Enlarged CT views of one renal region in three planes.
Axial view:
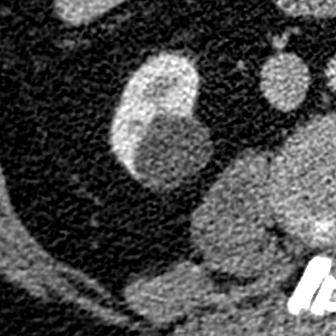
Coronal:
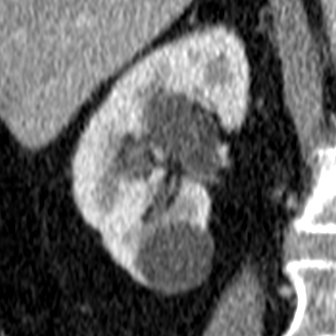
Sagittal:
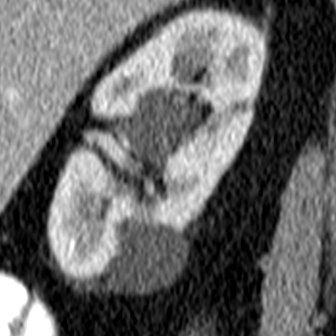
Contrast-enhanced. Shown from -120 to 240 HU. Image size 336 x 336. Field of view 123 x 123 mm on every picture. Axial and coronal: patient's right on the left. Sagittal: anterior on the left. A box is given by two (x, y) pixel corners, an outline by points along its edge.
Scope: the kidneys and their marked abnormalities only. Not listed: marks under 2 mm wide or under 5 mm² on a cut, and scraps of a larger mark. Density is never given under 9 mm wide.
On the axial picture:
Right kidney tissue: outline (161, 55) (180, 55) (182, 57) (186, 57) (190, 61) (194, 69) (194, 73) (198, 77) (198, 94) (194, 100) (194, 112) (188, 116) (171, 116) (167, 114) (158, 115) (146, 129) (146, 133) (142, 137) (142, 141) (136, 149) (134, 169) (131, 170) (117, 155) (117, 151) (113, 147) (113, 141) (111, 139) (113, 119) (117, 115) (119, 107) (123, 102) (125, 88) (130, 79) (147, 62); the slice crosses its lower pole.
Lesion of the right kidney, posterior part, 31 mm, at (132, 112)-(215, 192); attenuation near 10 HU, close to water in density, hypodense to the adjacent parenchyma (160 HU).
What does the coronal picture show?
Right kidney tissue: in two parts, outline (213, 27) (223, 27) (234, 32) (243, 46) (248, 67) (247, 104) (244, 118) (236, 128) (228, 129) (221, 121) (219, 115) (200, 96) (197, 94) (183, 94) (174, 99) (153, 106) (145, 119) (143, 128) (140, 132) (132, 135) (125, 141) (119, 157) (120, 168) (134, 177) (143, 178) (150, 189) (149, 202) (143, 212) (143, 217) (147, 222) (141, 234) (136, 259) (137, 267) (145, 282) (137, 282) (132, 274) (124, 272) (117, 259) (92, 229) (79, 210) (76, 197) (73, 193) (73, 159) (80, 139) (92, 116) (98, 110) (117, 81) (132, 65) (139, 62) (143, 57) (160, 46) (175, 41) (186, 35) and outline (188, 180) (199, 181) (206, 189) (207, 194) (210, 197) (211, 211) (207, 222) (207, 232) (202, 231) (188, 220) (170, 218) (175, 204) (175, 198) (178, 189).
- 30 mm lesion of the right kidney, medial lower pole, at (134, 217)-(217, 296).
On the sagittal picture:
Right kidney tissue: in two parts, outline (90, 140) (93, 142) (94, 149) (104, 165) (110, 179) (110, 187) (103, 201) (104, 209) (105, 210) (110, 203) (115, 200) (124, 202) (128, 209) (126, 218) (117, 228) (118, 245) (116, 255) (110, 259) (107, 265) (107, 272) (102, 275) (106, 278) (106, 284) (110, 287) (109, 290) (88, 290) (83, 286) (75, 285) (65, 277) (59, 268) (53, 252) (51, 240) (48, 235) (49, 212) (54, 201) (55, 192) (60, 184) (62, 173) (74, 152) (78, 148) (85, 146) and outline (206, 6) (214, 6) (223, 10) (232, 11) (261, 31) (265, 41) (266, 62) (263, 66) (262, 83) (257, 91) (255, 101) (235, 100) (231, 103) (230, 107) (234, 112) (240, 113) (251, 111) (253, 113) (253, 120) (249, 125) (247, 137) (229, 169) (219, 180) (214, 191) (195, 219) (188, 225) (189, 238) (186, 239) (181, 232) (167, 224) (159, 224) (153, 220) (147, 220) (133, 214) (140, 207) (151, 206) (163, 196) (166, 186) (165, 171) (171, 156) (194, 134) (199, 125) (207, 119) (211, 112) (211, 107) (206, 97) (204, 87) (206, 80) (205, 73) (202, 71) (184, 73) (174, 81) (169, 88) (153, 93) (132, 113) (120, 117) (101, 117) (96, 114) (94, 111) (94, 94) (95, 90) (109, 73) (142, 46) (165, 24) (192, 9).
34 mm lesion of the right kidney, lower pole, at (100, 215)-(190, 296).
8 mm lesion of the right kidney, posterior part, at (228, 97)-(255, 115).
Axial (132, 112)-(215, 192), coronal (134, 217)-(217, 296) and sagittal (100, 215)-(190, 296) show the same lesion: right kidney, posterior lower pole, 29 x 31 x 28 mm (transverse x AP x craniocaudal).